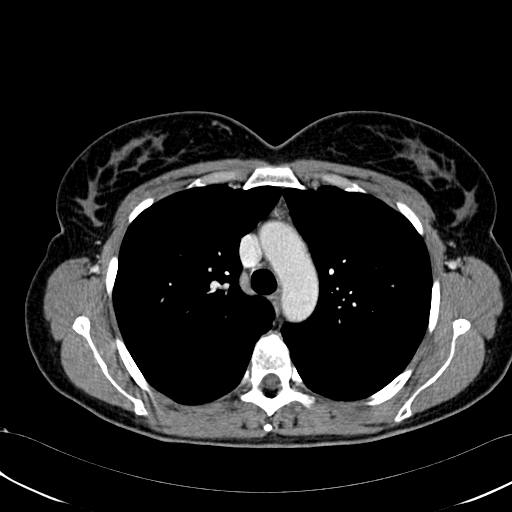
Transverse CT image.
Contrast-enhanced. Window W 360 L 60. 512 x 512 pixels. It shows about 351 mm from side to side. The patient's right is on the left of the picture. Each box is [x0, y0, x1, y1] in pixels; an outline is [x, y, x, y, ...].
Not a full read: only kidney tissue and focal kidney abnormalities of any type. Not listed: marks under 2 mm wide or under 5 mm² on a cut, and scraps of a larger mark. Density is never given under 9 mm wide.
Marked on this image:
This slice is roughly 16 cm above the level of the kidneys and shows no kidney.